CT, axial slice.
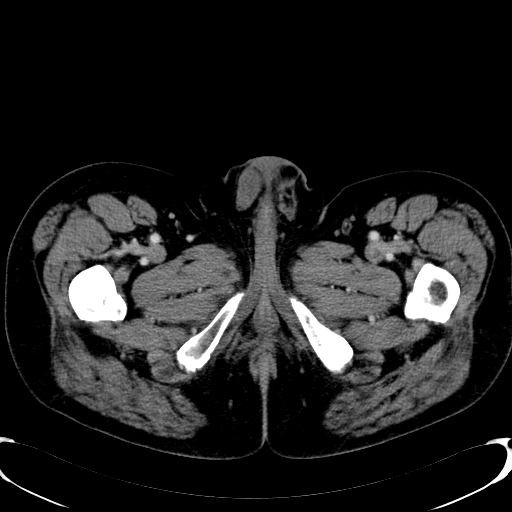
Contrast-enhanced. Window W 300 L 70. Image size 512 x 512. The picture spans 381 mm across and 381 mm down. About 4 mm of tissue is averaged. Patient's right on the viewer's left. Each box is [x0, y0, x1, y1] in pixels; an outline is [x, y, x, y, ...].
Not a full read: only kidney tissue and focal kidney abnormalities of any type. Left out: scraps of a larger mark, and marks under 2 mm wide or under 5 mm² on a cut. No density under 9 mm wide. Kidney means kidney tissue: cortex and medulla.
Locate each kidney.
No kidney is on this slice, which lies roughly 24 cm below the level of the kidneys.
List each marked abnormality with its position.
None.